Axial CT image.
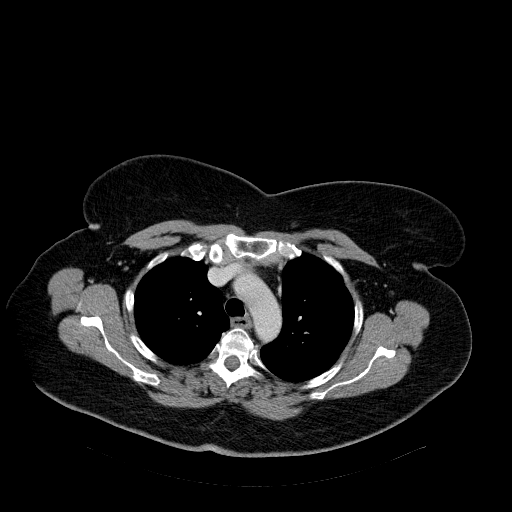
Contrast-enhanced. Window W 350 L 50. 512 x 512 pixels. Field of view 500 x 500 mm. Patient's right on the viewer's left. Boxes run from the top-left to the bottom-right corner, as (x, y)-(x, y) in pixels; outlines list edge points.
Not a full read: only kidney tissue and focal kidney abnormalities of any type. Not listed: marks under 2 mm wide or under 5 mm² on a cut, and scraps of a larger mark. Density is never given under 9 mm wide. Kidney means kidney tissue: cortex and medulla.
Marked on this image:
This slice is roughly 20 cm above the level of the kidneys and shows no kidney.